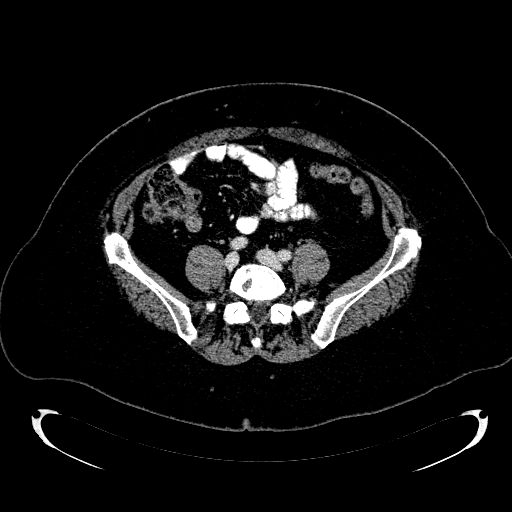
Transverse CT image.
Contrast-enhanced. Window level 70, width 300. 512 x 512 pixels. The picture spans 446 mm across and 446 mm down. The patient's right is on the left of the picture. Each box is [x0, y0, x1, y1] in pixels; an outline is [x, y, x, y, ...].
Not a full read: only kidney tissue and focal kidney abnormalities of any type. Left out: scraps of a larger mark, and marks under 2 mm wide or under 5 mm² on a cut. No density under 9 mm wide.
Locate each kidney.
No kidney is on this slice, which lies roughly 4 cm below the level of the kidneys.
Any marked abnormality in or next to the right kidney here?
No.
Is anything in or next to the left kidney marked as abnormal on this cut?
No.